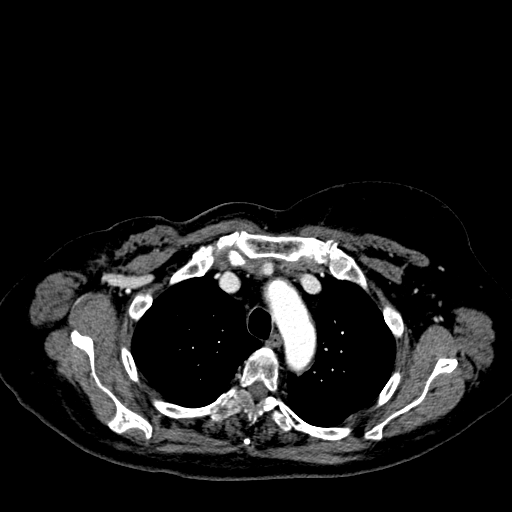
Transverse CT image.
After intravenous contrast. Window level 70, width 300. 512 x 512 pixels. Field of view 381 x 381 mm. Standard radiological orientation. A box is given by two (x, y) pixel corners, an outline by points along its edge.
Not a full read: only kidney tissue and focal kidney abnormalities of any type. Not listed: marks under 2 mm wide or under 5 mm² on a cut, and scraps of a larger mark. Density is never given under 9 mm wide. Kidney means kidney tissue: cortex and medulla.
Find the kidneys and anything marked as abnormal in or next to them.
No kidney is on this slice, which lies about 16 cm above the level of the kidneys.